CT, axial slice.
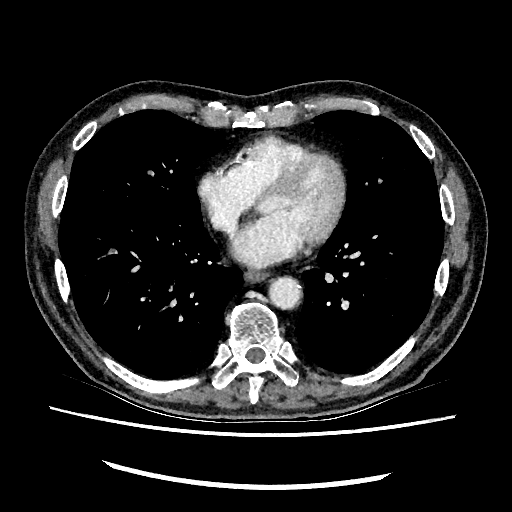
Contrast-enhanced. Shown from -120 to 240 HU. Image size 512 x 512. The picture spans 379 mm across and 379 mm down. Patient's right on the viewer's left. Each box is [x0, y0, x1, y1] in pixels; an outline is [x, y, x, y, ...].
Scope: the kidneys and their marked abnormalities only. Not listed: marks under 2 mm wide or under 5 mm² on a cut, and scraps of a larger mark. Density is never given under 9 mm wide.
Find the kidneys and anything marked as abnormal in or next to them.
This slice is roughly 10 cm above the level of the kidneys and shows no kidney.